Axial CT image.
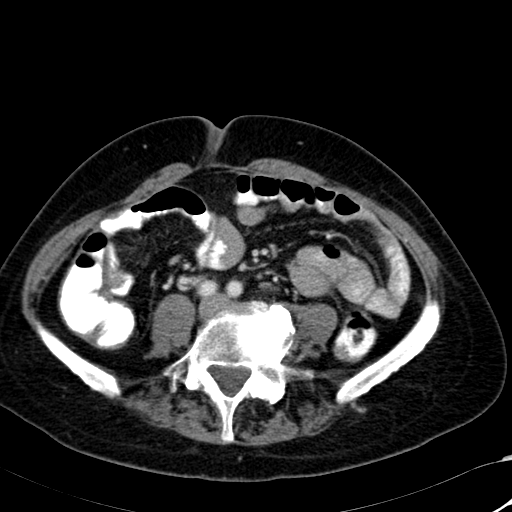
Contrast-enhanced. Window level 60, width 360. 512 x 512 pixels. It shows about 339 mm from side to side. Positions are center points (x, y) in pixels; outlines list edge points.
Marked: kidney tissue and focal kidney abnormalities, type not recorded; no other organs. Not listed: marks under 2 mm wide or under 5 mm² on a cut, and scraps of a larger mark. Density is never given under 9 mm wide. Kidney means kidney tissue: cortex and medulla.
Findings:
This slice is roughly 3 cm below the level of the kidney and shows no kidney.